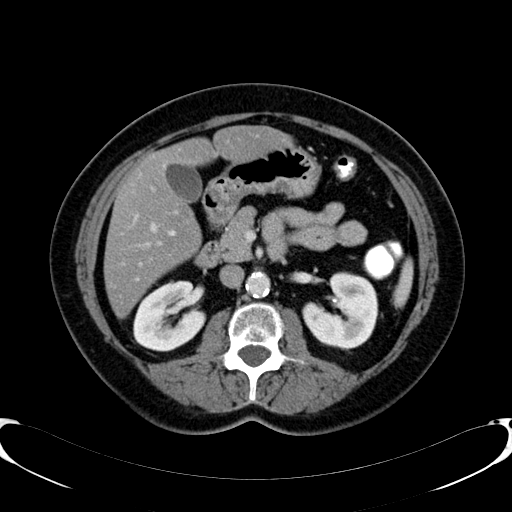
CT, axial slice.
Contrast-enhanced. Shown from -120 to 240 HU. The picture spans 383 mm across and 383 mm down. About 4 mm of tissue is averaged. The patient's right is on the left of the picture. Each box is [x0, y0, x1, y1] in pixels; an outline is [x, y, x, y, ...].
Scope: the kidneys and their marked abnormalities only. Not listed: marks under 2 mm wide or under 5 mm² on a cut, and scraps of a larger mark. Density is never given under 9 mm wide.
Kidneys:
The right renal parenchyma is at [132, 280, 207, 353], at the level of its middle third. The left renal parenchyma is at [301, 271, 380, 350]; the slice crosses its middle third.
No abnormality is recorded in either kidney on this cut.